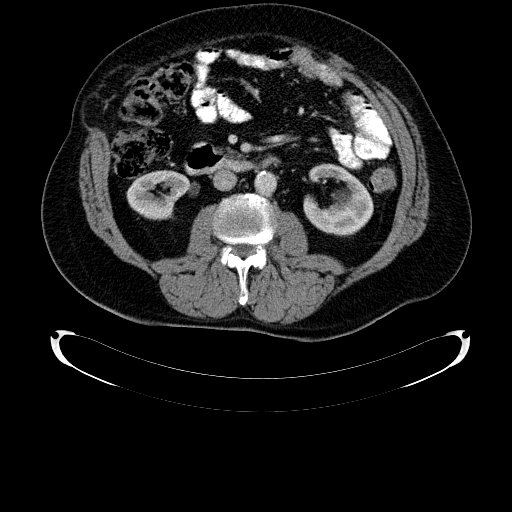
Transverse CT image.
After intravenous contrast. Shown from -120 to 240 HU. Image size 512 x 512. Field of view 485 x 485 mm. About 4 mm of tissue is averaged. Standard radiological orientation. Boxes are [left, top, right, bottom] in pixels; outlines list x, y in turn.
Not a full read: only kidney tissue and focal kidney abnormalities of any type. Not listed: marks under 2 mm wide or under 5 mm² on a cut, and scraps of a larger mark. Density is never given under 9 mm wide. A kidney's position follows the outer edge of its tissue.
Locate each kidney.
The right renal parenchyma is at [126, 168, 192, 222]. Left kidney tissue: outline [319, 165, 335, 165, 343, 168, 355, 176, 371, 195, 374, 206, 373, 214, 369, 221, 357, 232, 349, 235, 339, 235, 325, 232, 312, 224, 306, 216, 304, 211, 304, 199, 306, 196, 310, 196, 321, 209, 327, 209, 334, 203, 339, 203, 344, 206, 349, 206, 351, 204, 352, 193, 348, 189, 347, 184, 342, 178, 322, 177, 318, 182, 313, 182, 310, 179, 310, 171], cut through its mid portion.
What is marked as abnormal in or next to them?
21 mm abnormality of the left kidney, at [332, 188, 352, 207]; about 5 HU inside, lower than the kidney tissue beside it (about 90 HU).
The right kidney shows no marked abnormality here.